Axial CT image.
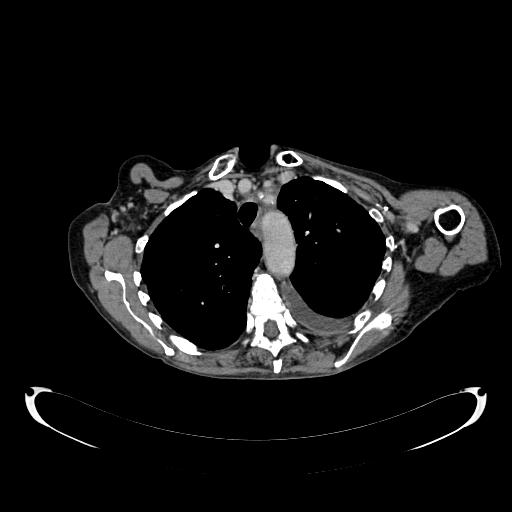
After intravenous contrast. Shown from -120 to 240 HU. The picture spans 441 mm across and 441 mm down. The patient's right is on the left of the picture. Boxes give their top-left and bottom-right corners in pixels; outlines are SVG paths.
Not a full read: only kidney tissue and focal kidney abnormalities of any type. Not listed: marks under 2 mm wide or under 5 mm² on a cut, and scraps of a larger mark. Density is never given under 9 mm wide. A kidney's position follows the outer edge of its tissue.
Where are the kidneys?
This slice is about 17 cm above the level of the kidneys and shows no kidney.
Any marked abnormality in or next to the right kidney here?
No.
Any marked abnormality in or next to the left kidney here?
No.